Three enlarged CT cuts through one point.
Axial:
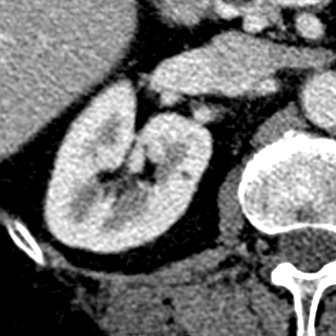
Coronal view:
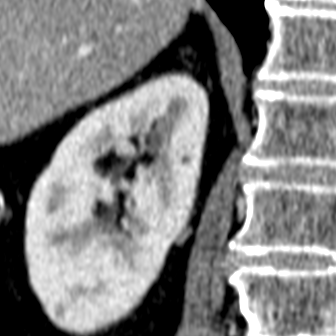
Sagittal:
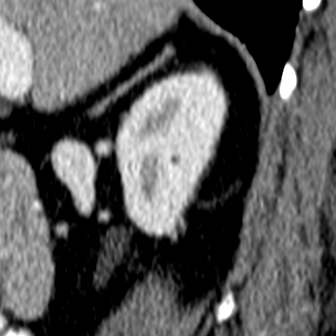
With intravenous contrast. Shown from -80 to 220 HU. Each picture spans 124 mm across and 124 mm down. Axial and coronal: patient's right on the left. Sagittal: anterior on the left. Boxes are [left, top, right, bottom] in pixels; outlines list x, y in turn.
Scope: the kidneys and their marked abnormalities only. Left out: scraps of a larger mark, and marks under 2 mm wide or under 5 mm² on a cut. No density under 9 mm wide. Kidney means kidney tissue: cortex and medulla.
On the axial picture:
Right kidney [41, 76, 216, 254].
[{"finding": "abnormality", "kidney": "right", "notes": "under 5 mm on this cut", "location": "[178, 168, 194, 182]"}]
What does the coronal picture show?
The right renal parenchyma is at [22, 73, 210, 335].
[{"finding": "abnormality", "kidney": "right", "notes": "only its edge is cut here", "location": "[54, 304, 67, 317]"},
{"finding": "abnormality", "kidney": "right", "notes": "under 5 mm on this cut", "location": "[179, 155, 193, 167]"}]
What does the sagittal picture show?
Right kidney [115, 69, 229, 241].
[{"finding": "abnormality", "kidney": "right", "notes": "smaller than 5 mm in this plane", "location": "[169, 155, 182, 167]"}]
Axial [178, 168, 194, 182], coronal [179, 155, 193, 167] and sagittal [169, 155, 182, 167] show the same abnormality: right kidney, medial part, at the junction of the mid portion and upper pole, under 5 mm on the axial cut.